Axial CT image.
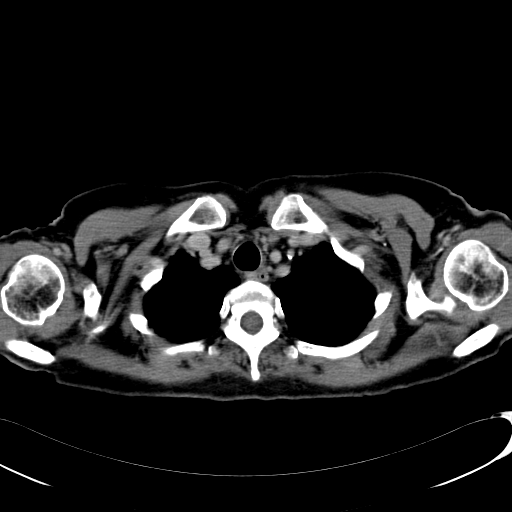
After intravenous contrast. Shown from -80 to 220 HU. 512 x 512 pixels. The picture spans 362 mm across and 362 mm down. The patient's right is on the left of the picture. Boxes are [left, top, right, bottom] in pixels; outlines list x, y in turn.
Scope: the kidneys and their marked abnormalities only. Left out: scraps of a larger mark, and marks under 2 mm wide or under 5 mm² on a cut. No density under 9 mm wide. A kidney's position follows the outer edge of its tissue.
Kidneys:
This slice is about 20 cm above the level of the kidneys and shows no kidney.